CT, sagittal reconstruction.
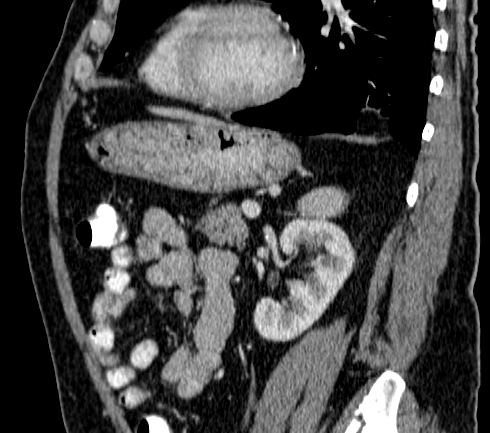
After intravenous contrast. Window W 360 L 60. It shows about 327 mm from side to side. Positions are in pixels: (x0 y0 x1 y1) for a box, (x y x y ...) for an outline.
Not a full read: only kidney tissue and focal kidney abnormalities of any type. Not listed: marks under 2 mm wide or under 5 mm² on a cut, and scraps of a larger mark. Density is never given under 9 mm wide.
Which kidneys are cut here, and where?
Left kidney (252 216 356 343).
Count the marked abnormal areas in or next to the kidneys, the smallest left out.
None.
No focal abnormality is marked in the left kidney on this image.